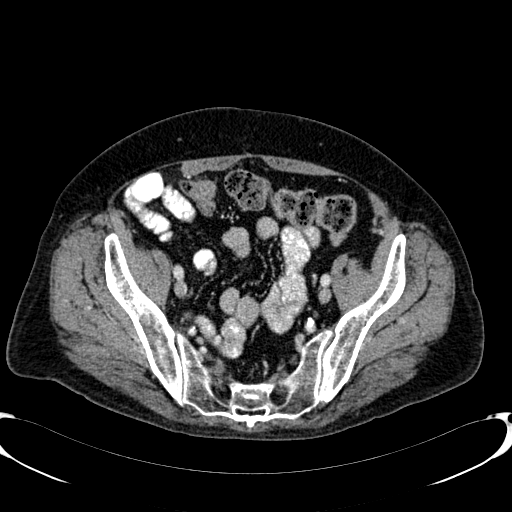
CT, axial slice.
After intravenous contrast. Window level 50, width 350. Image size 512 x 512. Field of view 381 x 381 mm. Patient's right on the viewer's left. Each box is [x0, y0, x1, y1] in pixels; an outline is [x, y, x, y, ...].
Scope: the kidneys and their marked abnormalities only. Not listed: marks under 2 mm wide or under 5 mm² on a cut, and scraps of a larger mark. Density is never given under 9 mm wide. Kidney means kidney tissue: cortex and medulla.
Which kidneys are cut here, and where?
The slice lies below the level of the kidney, by about 7 cm; no kidney tissue is cut.
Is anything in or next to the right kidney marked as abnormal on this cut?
No.
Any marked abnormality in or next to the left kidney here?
No.